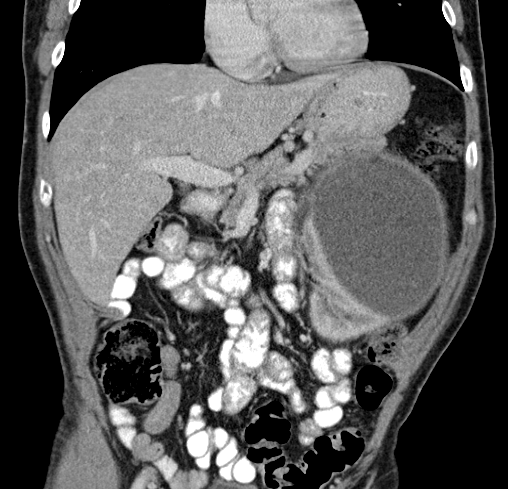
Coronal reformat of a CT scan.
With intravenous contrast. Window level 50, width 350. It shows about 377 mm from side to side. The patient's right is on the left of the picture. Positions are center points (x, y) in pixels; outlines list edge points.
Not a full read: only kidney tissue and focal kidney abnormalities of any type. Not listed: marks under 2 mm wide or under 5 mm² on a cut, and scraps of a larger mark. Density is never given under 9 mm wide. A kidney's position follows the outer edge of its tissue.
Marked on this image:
The right kidney is not seen on this cut. Left kidney tissue: outline (306, 197) (312, 211) (312, 226) (314, 237) (322, 249) (326, 262) (333, 271) (334, 279) (349, 293) (353, 299) (365, 307) (369, 308) (373, 314) (386, 316) (391, 318) (390, 321) (376, 327) (364, 330) (341, 340) (326, 339) (317, 331) (311, 306) (311, 265) (301, 244) (303, 234) (303, 225) (301, 218).
[{"finding": "focal lesion", "kidney": "left", "size": "13.1 x 9.7 cm", "density": "mean about 15 HU, close to water in density, darker than the nearby kidney tissue (about 90 HU)", "location": "outline (353, 148) (368, 148) (389, 154) (419, 171) (432, 186) (443, 210) (447, 233) (444, 247) (443, 274) (428, 302) (425, 305) (418, 308) (413, 313) (403, 318) (387, 318) (381, 315) (371, 314) (371, 311) (369, 309) (353, 300) (348, 293) (334, 280) (333, 273) (324, 259) (322, 250) (314, 239) (312, 229) (312, 213) (306, 196) (308, 189) (313, 179) (324, 169) (331, 166) (342, 152)"}]